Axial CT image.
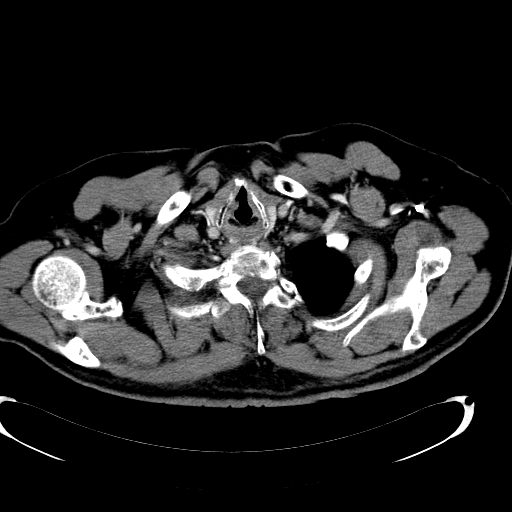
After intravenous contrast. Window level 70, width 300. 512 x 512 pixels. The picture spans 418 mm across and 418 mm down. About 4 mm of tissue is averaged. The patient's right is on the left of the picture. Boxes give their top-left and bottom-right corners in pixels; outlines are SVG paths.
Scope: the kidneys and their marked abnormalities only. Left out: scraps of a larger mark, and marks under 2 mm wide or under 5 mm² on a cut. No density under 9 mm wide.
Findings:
No kidney is on this slice, which lies roughly 26 cm above the level of the kidneys.